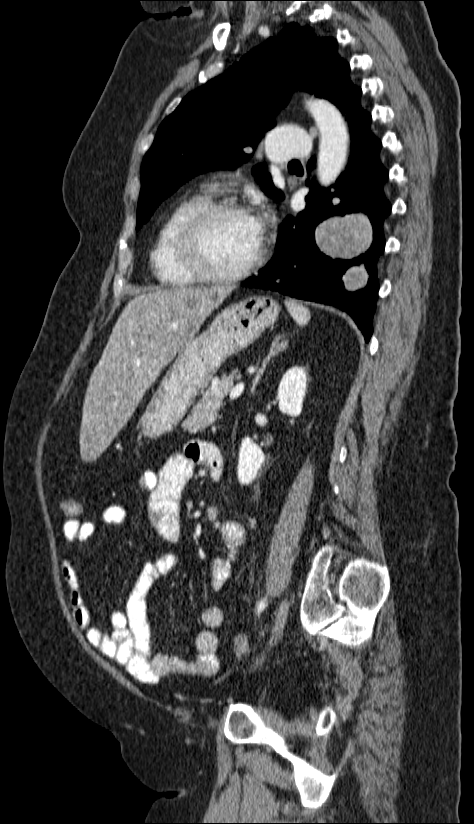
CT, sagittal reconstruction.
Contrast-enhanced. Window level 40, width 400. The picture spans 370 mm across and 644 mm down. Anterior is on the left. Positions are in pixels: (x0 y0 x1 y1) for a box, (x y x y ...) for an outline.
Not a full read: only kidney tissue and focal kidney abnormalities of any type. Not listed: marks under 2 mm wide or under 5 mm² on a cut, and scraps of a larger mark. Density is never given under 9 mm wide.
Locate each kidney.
Left kidney tissue: in two parts, outline (244 438 250 438 255 444 260 447 262 452 265 454 265 461 256 473 256 476 247 484 242 484 238 480 239 450 241 448) and outline (293 367 301 367 305 371 307 376 306 394 303 399 301 413 295 417 283 413 279 409 278 401 278 390 280 383 284 375 287 373 287 371).
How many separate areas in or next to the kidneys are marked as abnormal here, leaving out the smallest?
None.
No focal abnormality is marked in the left kidney on this image.